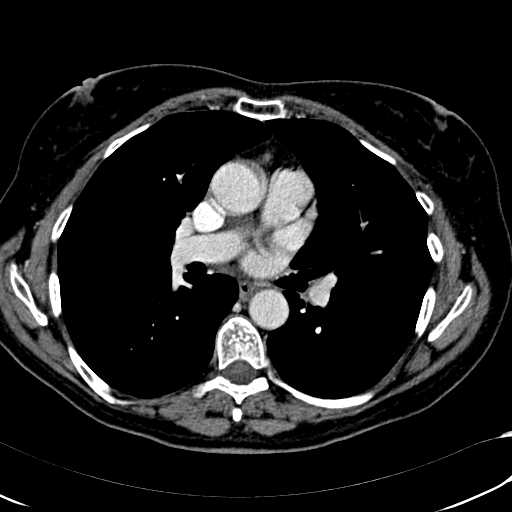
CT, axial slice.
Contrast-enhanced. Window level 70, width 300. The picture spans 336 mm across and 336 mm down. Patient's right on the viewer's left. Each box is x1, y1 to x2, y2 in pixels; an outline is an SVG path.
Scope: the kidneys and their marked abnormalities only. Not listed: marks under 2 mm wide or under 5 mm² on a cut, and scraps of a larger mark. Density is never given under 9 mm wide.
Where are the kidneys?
The slice lies above the level of the kidneys, by roughly 14 cm; no kidney tissue is cut.
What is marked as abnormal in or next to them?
None.